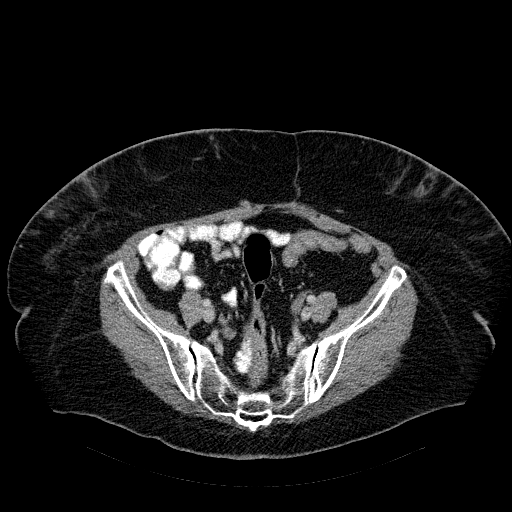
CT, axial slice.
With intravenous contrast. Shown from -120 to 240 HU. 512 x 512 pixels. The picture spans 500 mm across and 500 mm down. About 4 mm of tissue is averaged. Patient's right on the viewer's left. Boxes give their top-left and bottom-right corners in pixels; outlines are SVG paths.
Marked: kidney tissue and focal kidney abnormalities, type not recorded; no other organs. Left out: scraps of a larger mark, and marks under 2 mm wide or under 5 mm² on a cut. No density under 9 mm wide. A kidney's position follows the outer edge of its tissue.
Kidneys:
The slice lies below the level of the kidneys, by about 12 cm; no kidney tissue is cut.